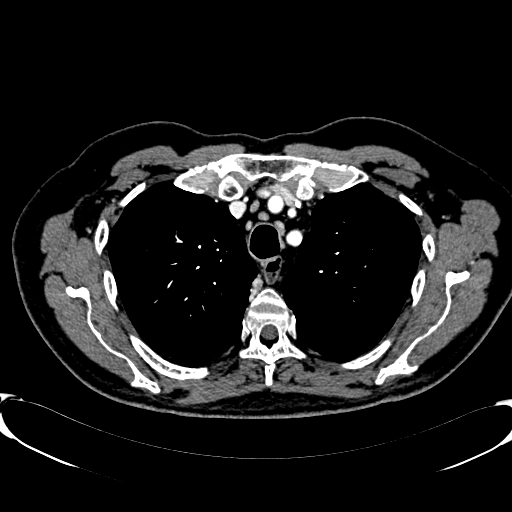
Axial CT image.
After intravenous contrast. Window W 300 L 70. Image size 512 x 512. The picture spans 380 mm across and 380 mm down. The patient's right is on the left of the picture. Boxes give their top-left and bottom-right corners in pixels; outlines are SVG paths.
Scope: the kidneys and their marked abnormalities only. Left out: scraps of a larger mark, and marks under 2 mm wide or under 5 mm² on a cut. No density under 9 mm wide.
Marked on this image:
No kidney is on this slice, which lies about 24 cm above the level of the kidneys.